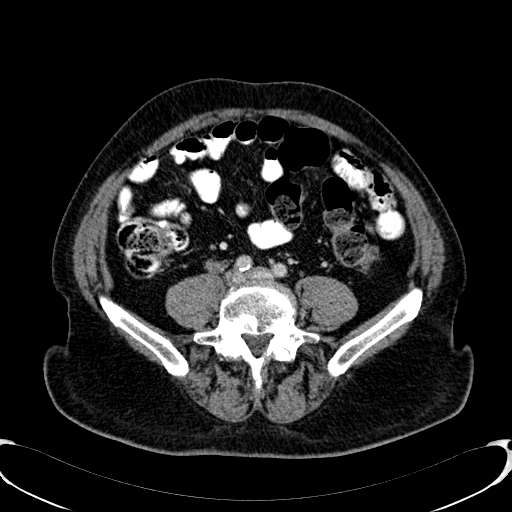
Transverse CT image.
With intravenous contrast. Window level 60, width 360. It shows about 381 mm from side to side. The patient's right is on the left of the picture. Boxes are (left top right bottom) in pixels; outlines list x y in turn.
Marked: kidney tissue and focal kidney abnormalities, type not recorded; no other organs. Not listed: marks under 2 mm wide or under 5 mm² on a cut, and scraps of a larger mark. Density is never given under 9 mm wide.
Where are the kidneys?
The slice lies below the level of the kidneys, by about 4 cm; no kidney tissue is cut.
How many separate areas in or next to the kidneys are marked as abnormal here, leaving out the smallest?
None.